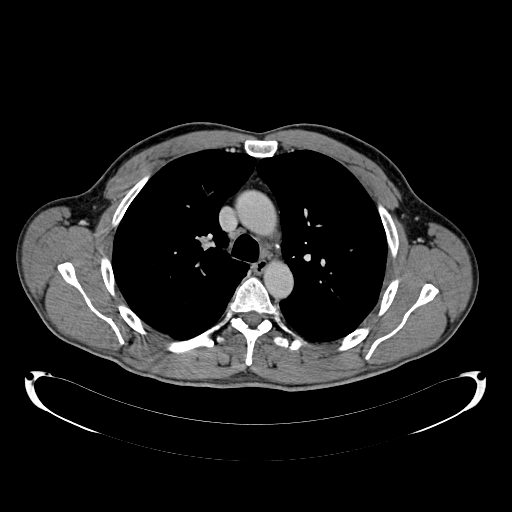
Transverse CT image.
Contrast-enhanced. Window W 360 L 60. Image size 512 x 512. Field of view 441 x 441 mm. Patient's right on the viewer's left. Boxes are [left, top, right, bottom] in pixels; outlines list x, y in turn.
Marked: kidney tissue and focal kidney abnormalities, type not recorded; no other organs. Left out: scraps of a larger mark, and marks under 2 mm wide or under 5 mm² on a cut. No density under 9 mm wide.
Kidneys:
The slice lies above the level of the kidneys, by about 20 cm; no kidney tissue is cut.